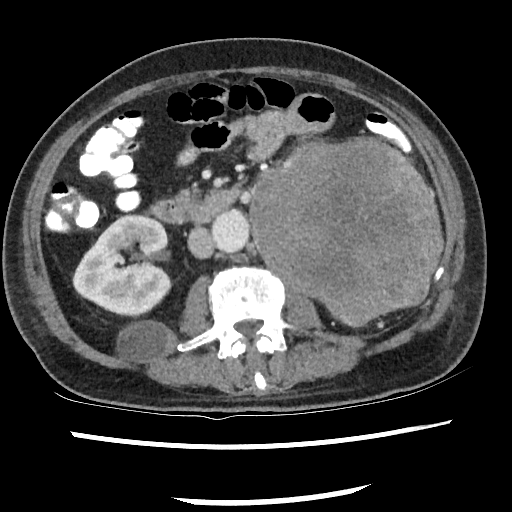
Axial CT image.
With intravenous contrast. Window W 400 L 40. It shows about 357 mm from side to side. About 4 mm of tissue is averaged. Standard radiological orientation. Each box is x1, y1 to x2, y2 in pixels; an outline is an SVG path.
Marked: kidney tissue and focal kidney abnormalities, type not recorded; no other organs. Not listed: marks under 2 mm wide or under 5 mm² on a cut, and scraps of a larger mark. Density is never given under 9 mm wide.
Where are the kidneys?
The right renal parenchyma is at x1=71 y1=215 x2=173 y2=319; the slice crosses its middle third. No left kidney tissue is outlined on this cut, only the abnormality.
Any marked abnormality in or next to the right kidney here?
No. No focal abnormality is marked in the right kidney on this image.
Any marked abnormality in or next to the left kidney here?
Yes. Abnormality of the left kidney, 141 x 124 mm, outline M369 139H379L400 150L404 156L418 170L440 219L444 250L441 252L440 257L438 259L434 273L425 291L424 299L418 306L410 308H395H394L397 310H394L393 312L379 313L374 318L368 321V323H365L364 324L366 326L352 327L344 324L325 303L313 301L316 299L306 295L298 294L285 286L280 281L267 264L257 242L250 212V203L252 194L261 179L269 172L277 169L285 160L290 151L303 141L321 143H347Z; mean about 50 HU.